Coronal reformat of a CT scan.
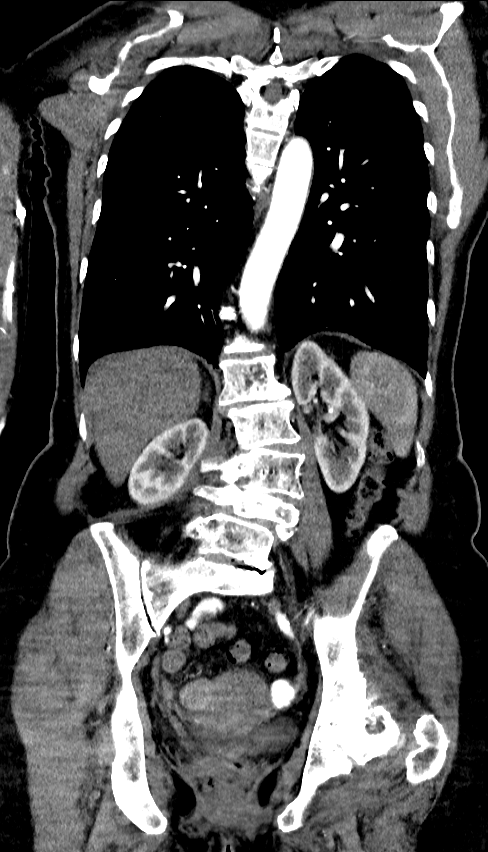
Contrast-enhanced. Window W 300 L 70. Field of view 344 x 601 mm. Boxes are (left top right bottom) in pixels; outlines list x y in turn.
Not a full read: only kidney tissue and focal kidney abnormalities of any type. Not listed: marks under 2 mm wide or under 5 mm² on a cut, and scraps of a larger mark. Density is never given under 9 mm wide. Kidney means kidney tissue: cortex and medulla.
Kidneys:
Right kidney tissue: outline (193 419 200 419 206 424 206 445 193 463 184 485 172 496 154 506 144 506 136 502 131 495 128 487 133 465 153 439 163 433 172 425 183 423). Left kidney tissue: outline (306 341 312 341 317 344 323 353 332 359 338 366 352 387 362 398 369 420 369 432 365 443 366 456 364 462 358 472 356 480 353 485 342 493 337 493 329 487 316 454 314 440 315 436 317 435 326 437 335 446 334 449 338 454 341 452 344 449 344 447 349 444 347 438 344 436 347 427 346 418 342 413 337 412 329 403 321 397 321 392 319 389 317 391 315 396 316 399 310 403 299 403 294 393 292 376 293 359 296 350).
No focal lesion is recorded in either kidney on this cut.